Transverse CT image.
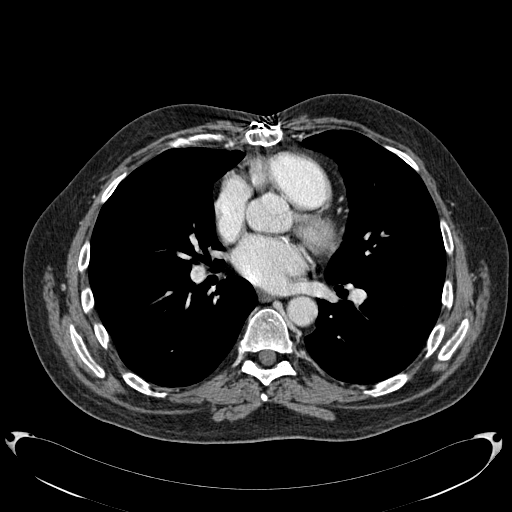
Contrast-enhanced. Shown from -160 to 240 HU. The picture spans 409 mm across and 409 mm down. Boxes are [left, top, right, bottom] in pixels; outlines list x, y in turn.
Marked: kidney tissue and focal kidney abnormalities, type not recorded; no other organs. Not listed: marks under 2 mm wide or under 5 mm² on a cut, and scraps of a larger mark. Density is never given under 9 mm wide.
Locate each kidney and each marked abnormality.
No kidney is on this slice, which lies roughly 10 cm above the level of the kidneys.